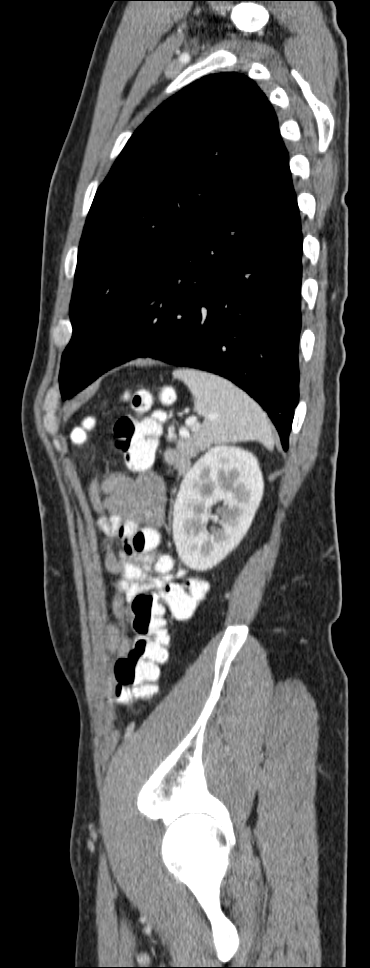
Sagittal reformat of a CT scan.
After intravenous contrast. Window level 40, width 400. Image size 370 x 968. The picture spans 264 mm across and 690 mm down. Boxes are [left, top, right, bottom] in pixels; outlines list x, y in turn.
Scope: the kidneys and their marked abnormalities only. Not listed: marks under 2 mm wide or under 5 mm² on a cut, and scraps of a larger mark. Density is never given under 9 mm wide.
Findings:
The left renal parenchyma is at [171, 442, 266, 572].
The left kidney shows no marked abnormality here.